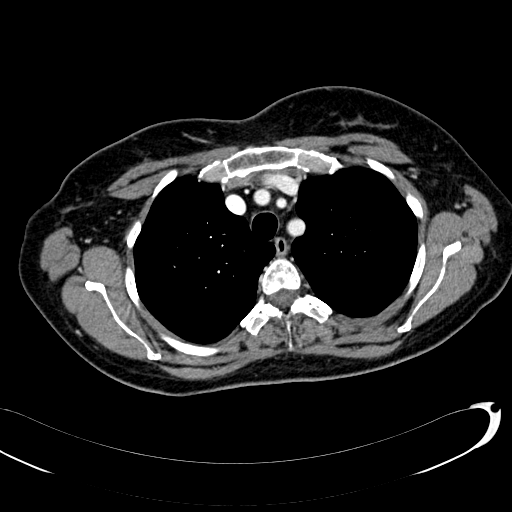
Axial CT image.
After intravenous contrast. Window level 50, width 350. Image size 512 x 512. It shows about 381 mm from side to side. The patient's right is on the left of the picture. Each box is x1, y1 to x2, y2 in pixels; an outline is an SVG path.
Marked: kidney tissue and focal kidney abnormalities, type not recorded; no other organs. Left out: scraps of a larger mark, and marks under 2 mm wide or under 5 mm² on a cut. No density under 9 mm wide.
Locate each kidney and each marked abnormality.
No kidney is on this slice, which lies about 22 cm above the level of the kidneys.